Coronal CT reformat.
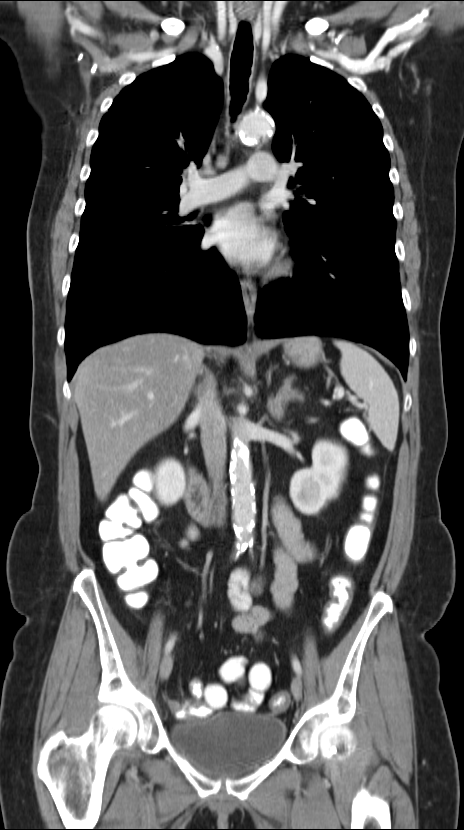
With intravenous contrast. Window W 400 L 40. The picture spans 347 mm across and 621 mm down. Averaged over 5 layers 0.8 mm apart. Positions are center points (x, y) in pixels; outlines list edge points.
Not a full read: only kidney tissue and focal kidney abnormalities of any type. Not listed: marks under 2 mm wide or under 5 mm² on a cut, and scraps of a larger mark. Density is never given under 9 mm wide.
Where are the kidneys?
Right kidney tissue: outline (164, 459) (172, 459) (180, 463) (185, 473) (184, 494) (173, 505) (161, 505) (158, 501) (157, 493) (155, 491) (154, 479) (152, 475). Left kidney tissue: outline (322, 440) (333, 441) (341, 445) (347, 454) (348, 465) (345, 469) (343, 483) (340, 486) (339, 491) (333, 500) (319, 512) (313, 514) (304, 514) (297, 509) (291, 500) (291, 481) (294, 473) (298, 470) (310, 467) (312, 465) (313, 448) (316, 442).
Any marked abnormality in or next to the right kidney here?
No. No focal abnormality is marked in the right kidney on this image.
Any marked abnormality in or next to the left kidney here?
None to list on this cut.